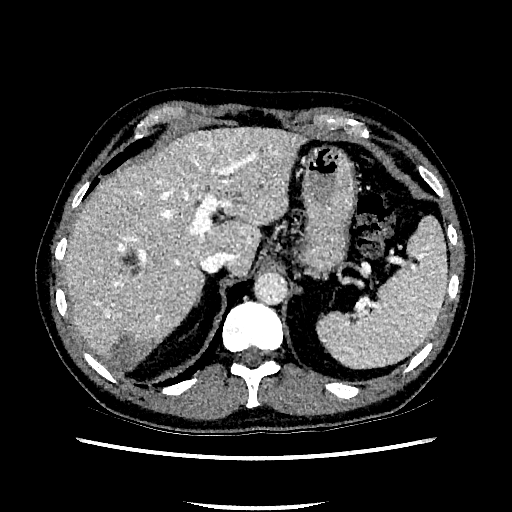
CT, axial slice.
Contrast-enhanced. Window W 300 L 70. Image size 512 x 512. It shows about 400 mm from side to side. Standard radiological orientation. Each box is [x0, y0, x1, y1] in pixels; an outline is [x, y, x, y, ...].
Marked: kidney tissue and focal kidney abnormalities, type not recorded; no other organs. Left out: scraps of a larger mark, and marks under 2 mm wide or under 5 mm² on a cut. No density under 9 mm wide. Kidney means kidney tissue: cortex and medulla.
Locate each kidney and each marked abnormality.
This slice is less than 3 cm above the level of the kidneys and shows no kidney.